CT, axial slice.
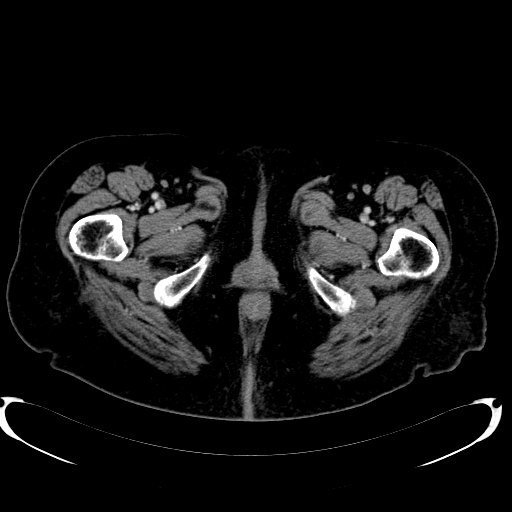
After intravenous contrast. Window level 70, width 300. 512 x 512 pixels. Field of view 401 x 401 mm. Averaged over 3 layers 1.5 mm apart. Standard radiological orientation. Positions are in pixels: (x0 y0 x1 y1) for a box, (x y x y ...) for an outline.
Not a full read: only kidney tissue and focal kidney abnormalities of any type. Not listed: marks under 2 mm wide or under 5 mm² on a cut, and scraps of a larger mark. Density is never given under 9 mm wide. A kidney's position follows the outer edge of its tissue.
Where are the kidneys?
No kidney is on this slice, which lies about 20 cm below the level of the kidneys.
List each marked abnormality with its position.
None.